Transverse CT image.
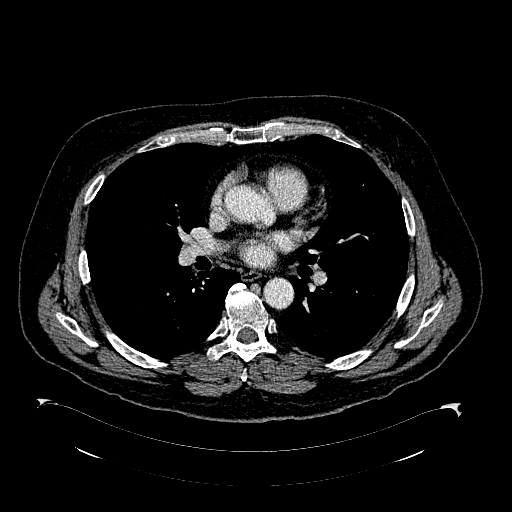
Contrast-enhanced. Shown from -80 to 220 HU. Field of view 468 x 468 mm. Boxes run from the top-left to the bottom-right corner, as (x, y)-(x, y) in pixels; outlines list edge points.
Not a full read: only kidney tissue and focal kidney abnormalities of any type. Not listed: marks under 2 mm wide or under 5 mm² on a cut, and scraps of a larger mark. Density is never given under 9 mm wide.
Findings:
No kidney is on this slice, which lies about 13 cm above the level of the kidneys.